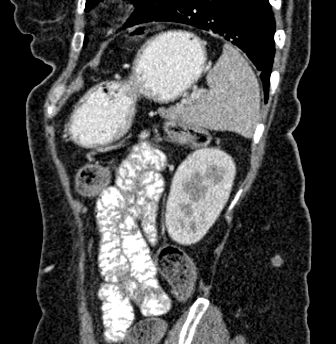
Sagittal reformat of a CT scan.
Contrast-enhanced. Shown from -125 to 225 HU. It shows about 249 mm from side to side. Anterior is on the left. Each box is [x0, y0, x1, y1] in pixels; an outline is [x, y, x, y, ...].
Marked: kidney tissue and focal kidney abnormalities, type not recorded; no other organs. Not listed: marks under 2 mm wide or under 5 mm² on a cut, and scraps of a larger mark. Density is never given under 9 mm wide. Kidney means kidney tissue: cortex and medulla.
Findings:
Left kidney tissue: outline [202, 147, 207, 149, 211, 149, 215, 147, 225, 151, 232, 158, 236, 168, 235, 181, 233, 183, 233, 188, 231, 195, 228, 199, 228, 203, 221, 212, 216, 222, 205, 234, 205, 236, 194, 244, 181, 245, 175, 242, 170, 237, 166, 228, 165, 216, 167, 200, 169, 198, 171, 183, 175, 172, 181, 163, 194, 150, 200, 149].
No lesion is recorded in the left kidney on this cut.